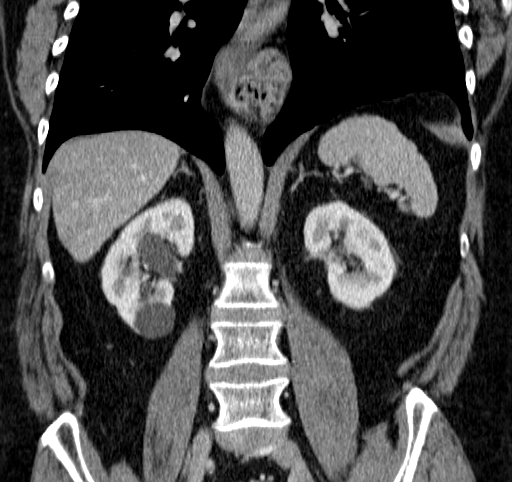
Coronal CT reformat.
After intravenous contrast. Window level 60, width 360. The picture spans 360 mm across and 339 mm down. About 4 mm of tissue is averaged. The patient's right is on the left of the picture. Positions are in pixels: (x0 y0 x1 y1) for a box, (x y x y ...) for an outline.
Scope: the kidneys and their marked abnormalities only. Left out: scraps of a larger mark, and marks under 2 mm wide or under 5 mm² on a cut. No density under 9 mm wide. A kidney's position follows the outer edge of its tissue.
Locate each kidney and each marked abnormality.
Right kidney tissue: in two parts, outline (173 198 183 199 188 203 188 205 191 208 194 222 193 247 189 254 182 256 179 254 177 247 167 235 157 235 150 237 144 240 138 247 137 255 128 261 126 268 126 270 129 274 136 270 137 271 141 284 139 294 139 299 141 304 136 312 133 329 129 327 126 321 105 296 102 287 102 267 111 246 131 220 146 209 154 207 159 203 162 203) and outline (163 279 169 280 174 288 174 296 172 298 172 302 170 307 160 301 153 301 152 300 152 297 155 293 156 285). Left kidney (302 198 398 311).
- The right kidney has a lesion of 31 mm, medial lower pole, outline (143 301 161 301 176 312 174 325 170 333 153 339 148 339 139 333 134 327 134 320 136 311); attenuation near 10 HU, hypodense to the adjacent parenchyma (150 HU).
The left kidney shows no marked lesion here.